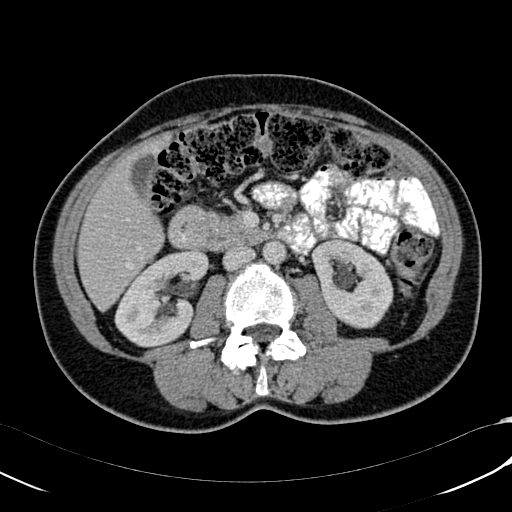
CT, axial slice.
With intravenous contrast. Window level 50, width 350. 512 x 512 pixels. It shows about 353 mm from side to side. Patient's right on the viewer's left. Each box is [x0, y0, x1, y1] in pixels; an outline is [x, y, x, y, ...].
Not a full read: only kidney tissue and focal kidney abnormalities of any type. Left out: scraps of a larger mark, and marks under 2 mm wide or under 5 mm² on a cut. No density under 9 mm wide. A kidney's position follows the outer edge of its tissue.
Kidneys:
The right renal parenchyma is at [113, 250, 211, 348], at the level of its interpolar region. Left kidney tissue: [310, 237, 395, 329].
No abnormality is recorded in either kidney on this cut.